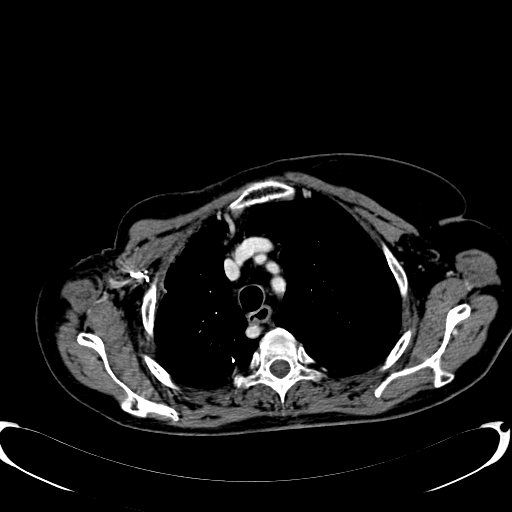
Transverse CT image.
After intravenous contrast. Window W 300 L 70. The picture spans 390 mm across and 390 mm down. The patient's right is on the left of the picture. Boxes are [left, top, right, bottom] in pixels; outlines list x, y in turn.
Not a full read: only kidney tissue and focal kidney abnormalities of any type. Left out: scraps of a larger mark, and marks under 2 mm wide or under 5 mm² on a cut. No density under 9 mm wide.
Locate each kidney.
No kidney is on this slice, which lies about 22 cm above the level of the kidney.
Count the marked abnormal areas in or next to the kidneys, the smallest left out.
None.